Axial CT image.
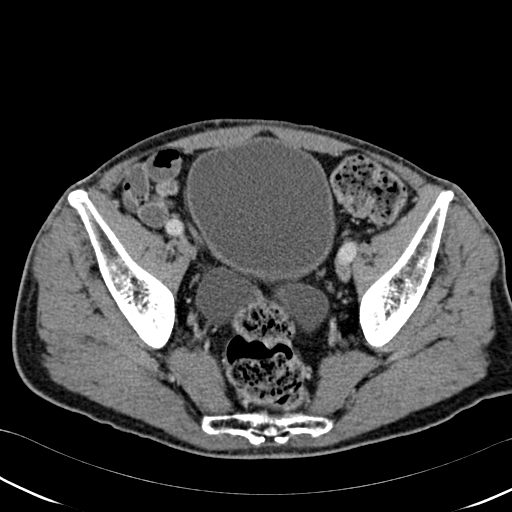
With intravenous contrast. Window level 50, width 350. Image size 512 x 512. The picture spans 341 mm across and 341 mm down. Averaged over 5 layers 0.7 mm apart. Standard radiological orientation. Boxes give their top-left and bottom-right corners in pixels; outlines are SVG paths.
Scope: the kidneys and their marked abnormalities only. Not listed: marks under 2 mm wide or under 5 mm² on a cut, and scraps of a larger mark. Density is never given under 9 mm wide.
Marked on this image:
The slice lies below the level of the kidneys, by about 13 cm; no kidney tissue is cut.